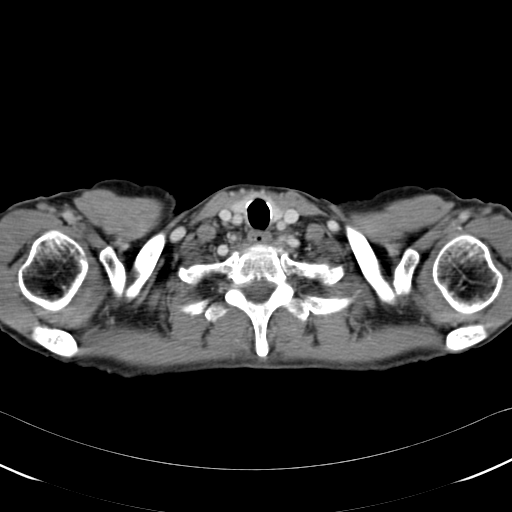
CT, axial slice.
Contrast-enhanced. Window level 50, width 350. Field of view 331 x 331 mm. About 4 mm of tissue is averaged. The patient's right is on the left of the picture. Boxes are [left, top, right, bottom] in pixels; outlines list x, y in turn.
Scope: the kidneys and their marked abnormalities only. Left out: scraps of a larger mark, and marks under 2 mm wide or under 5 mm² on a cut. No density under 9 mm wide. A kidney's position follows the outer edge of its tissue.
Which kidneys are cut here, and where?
This slice is about 25 cm above the level of the kidneys and shows no kidney.
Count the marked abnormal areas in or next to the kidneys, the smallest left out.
None.